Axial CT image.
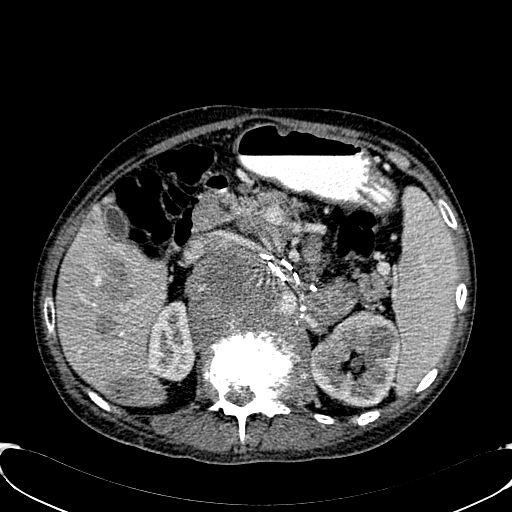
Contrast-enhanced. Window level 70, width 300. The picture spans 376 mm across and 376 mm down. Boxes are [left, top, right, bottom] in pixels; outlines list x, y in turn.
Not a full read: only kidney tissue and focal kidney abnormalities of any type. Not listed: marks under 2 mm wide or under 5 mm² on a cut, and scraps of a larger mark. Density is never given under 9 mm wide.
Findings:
Right kidney tissue: outline [176, 303, 182, 303, 185, 308, 186, 319, 193, 340, 194, 364, 184, 378, 174, 381, 155, 374, 149, 364, 149, 355, 150, 338, 155, 328, 155, 324, 159, 315, 163, 310, 170, 305]; the slice crosses its upper third. Left kidney tissue: outline [358, 314, 373, 314, 385, 318, 398, 332, 399, 341, 398, 359, 396, 362, 396, 368, 394, 371, 393, 381, 391, 383, 390, 388, 380, 401, 375, 402, 374, 402, 376, 403, 374, 405, 368, 406, 353, 405, 344, 400, 330, 397, 317, 383, 313, 376, 311, 363, 311, 355, 313, 350, 315, 352, 320, 346, 324, 344, 339, 325, 346, 321, 347, 319].
No lesion is recorded in either kidney on this cut.